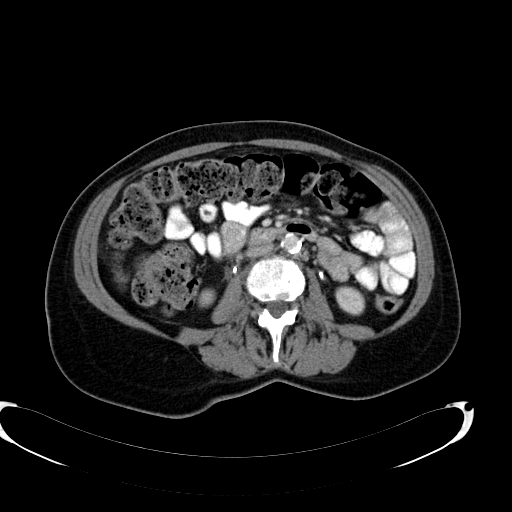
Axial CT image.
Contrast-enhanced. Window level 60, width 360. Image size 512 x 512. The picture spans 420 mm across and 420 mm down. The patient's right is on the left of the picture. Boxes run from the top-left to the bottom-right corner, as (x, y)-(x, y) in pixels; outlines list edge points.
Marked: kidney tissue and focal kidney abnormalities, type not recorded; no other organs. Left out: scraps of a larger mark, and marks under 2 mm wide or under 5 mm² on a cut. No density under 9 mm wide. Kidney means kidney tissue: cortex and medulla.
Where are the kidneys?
The right renal parenchyma is at (197, 287)-(217, 308), cut through its lower third. The left renal parenchyma is at (333, 284)-(368, 318), cut through its lower third.
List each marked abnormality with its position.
No focal abnormality is marked in either kidney on this image.